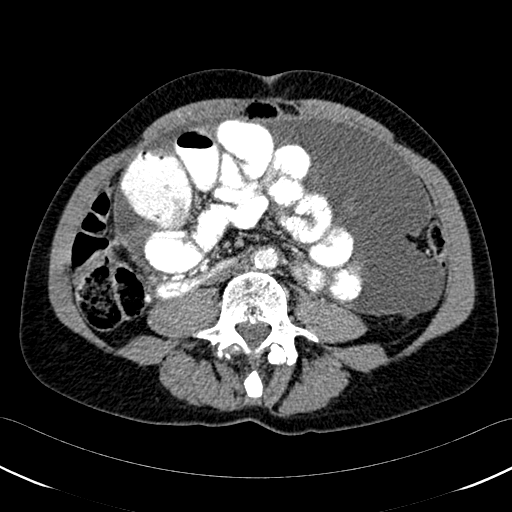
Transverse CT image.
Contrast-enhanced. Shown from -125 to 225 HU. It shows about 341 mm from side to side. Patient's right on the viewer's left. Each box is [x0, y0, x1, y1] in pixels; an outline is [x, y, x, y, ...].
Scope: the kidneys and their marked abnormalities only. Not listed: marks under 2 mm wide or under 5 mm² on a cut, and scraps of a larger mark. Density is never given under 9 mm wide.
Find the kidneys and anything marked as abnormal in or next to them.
No kidney is on this slice, which lies less than 3 cm below the level of the kidneys.